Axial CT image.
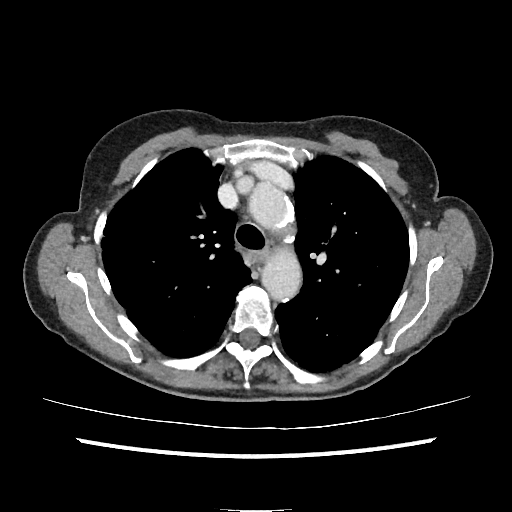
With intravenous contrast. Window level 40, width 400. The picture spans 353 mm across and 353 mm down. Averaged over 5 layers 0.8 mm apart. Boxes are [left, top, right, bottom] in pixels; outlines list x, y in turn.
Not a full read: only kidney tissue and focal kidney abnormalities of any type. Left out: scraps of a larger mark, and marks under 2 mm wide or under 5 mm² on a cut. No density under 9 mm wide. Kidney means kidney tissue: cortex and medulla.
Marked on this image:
The slice lies above the level of the kidneys, by roughly 18 cm; no kidney tissue is cut.